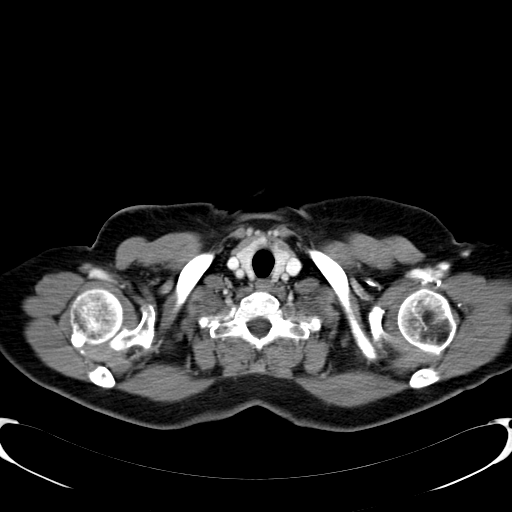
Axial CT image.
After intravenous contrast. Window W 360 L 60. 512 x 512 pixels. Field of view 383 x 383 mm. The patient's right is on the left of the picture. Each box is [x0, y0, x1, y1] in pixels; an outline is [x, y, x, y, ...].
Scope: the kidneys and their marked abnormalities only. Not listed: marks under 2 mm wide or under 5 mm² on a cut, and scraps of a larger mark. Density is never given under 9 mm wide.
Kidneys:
This slice is roughly 27 cm above the level of the kidneys and shows no kidney.